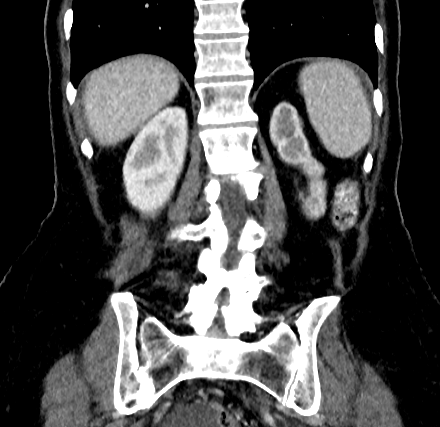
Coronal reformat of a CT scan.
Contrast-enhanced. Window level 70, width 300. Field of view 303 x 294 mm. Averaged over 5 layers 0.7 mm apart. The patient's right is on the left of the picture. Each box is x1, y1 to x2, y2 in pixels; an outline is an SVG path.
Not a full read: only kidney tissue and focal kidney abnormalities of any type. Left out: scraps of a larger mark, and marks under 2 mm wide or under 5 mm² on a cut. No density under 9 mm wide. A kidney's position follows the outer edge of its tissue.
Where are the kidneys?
Right kidney tissue: x1=122 y1=105 x2=190 y2=216. The left renal parenchyma is at x1=268 y1=99 x2=327 y2=219.
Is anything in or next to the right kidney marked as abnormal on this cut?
No. No focal abnormality is marked in the right kidney on this image.
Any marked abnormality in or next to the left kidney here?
No. No lesion is recorded in the left kidney on this cut.